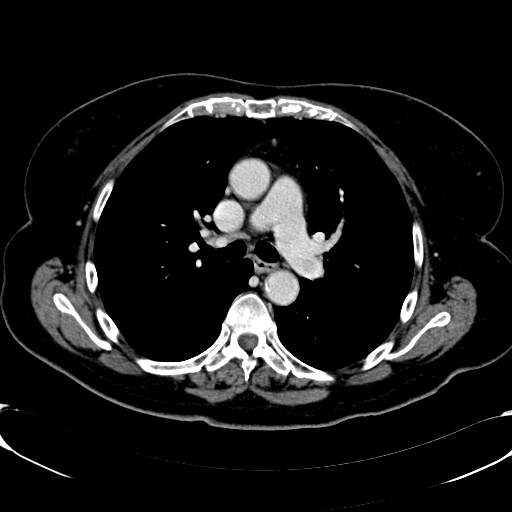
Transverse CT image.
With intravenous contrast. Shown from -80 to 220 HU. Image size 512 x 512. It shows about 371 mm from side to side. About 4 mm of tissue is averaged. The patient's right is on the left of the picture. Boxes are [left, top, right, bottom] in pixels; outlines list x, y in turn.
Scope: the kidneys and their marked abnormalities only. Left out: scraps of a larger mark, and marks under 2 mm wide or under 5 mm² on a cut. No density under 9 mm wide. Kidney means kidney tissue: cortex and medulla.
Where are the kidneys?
The slice lies above the level of the kidneys, by roughly 13 cm; no kidney tissue is cut.
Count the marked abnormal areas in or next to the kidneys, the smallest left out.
None.